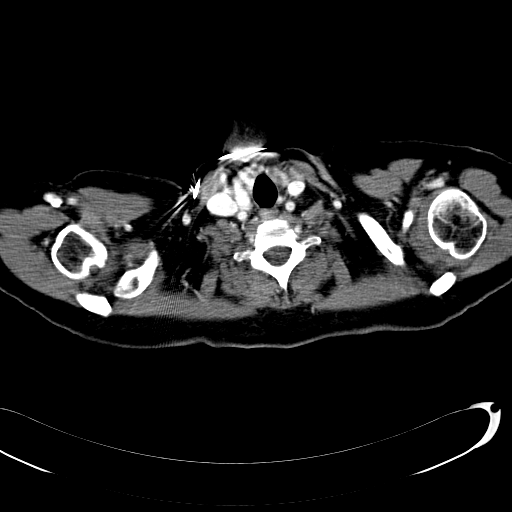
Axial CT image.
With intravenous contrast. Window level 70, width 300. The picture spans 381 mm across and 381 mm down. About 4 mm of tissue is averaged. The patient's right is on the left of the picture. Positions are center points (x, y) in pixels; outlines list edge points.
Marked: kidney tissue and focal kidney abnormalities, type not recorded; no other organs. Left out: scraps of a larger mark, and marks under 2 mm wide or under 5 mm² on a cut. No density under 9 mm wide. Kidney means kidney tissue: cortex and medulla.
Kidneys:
The slice lies above the level of the kidneys, by about 28 cm; no kidney tissue is cut.